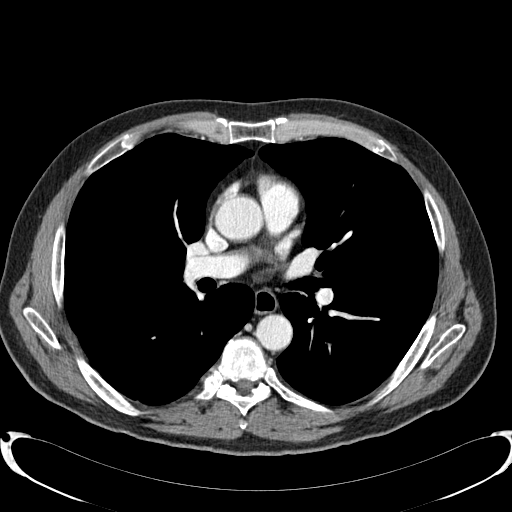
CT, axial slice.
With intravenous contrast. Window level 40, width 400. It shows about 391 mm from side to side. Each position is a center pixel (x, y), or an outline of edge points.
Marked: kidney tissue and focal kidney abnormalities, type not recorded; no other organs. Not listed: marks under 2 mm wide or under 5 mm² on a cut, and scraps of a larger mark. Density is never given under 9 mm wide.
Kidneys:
This slice is about 17 cm above the level of the kidney and shows no kidney.